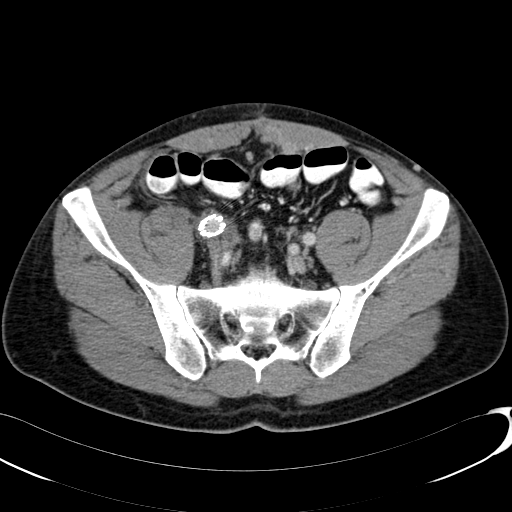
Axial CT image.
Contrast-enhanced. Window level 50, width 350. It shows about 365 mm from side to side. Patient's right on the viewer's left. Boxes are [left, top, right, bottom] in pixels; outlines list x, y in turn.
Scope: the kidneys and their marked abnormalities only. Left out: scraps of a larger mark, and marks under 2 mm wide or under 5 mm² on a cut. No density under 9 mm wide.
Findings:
The slice lies below the level of the kidneys, by about 10 cm; no kidney tissue is cut.